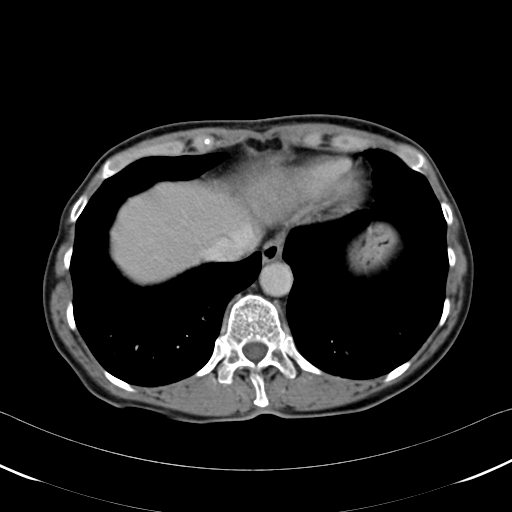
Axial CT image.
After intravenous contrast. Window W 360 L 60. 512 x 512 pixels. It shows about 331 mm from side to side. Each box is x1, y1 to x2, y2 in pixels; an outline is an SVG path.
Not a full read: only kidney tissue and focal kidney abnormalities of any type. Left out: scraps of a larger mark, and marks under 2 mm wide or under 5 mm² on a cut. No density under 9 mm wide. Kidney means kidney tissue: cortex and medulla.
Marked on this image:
The slice lies above the level of the kidneys, by about 4 cm; no kidney tissue is cut.